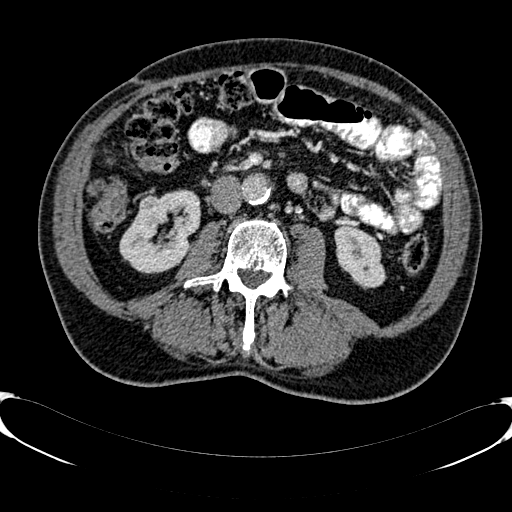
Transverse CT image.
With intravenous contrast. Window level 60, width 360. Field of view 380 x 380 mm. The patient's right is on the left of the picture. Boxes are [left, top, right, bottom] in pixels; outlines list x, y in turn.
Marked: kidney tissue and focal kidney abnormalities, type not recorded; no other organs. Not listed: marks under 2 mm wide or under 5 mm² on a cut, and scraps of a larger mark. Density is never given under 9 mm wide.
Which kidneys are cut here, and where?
The right renal parenchyma is at [118, 188, 203, 276]. Left kidney [333, 224, 387, 289], at the level of its lower pole.
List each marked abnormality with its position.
Lesion of the right kidney, anterior part, 8 mm, at [144, 198, 155, 210].
No focal abnormality is marked in the left kidney on this image.